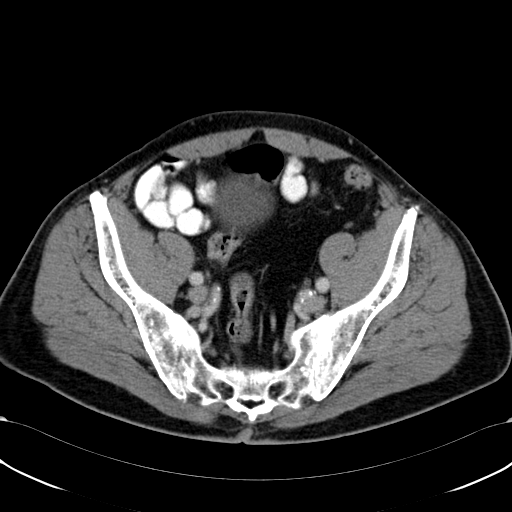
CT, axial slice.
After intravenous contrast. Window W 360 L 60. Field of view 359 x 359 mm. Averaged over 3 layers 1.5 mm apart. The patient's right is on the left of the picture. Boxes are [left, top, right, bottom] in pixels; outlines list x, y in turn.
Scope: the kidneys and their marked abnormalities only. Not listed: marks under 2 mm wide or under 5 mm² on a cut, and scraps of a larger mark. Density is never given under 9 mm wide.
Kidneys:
The slice lies below the level of the kidneys, by roughly 9 cm; no kidney tissue is cut.